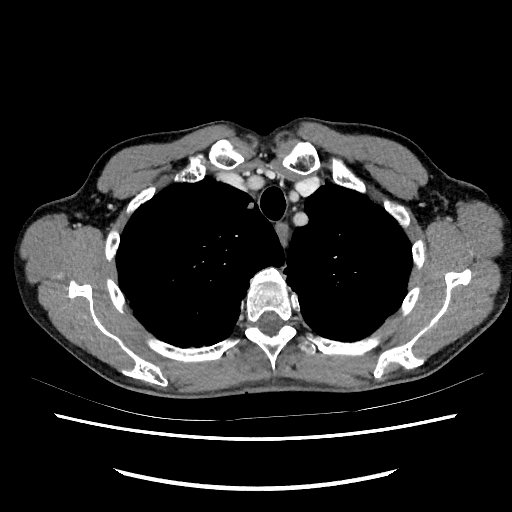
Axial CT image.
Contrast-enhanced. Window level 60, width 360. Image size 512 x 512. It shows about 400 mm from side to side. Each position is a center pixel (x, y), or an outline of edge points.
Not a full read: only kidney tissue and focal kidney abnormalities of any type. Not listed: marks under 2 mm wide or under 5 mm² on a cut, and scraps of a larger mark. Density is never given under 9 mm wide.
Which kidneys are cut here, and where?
The slice lies above the level of the kidneys, by about 22 cm; no kidney tissue is cut.
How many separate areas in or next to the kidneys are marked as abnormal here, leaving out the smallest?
None.